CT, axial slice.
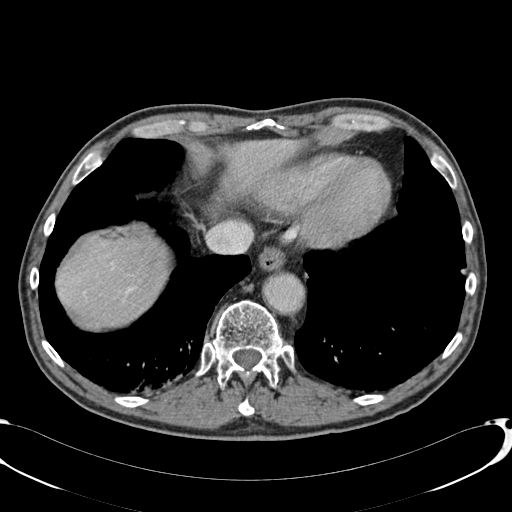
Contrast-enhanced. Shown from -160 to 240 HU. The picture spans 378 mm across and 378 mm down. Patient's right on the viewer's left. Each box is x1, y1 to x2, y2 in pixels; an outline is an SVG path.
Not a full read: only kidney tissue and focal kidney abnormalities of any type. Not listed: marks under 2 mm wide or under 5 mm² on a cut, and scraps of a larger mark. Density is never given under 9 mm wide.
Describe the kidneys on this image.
No kidney is on this slice, which lies about 5 cm above the level of the kidneys.